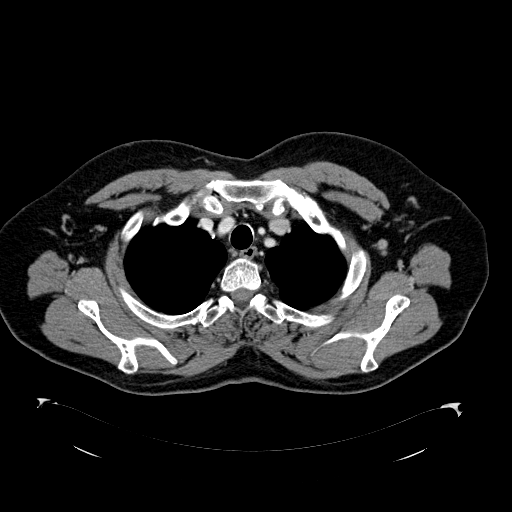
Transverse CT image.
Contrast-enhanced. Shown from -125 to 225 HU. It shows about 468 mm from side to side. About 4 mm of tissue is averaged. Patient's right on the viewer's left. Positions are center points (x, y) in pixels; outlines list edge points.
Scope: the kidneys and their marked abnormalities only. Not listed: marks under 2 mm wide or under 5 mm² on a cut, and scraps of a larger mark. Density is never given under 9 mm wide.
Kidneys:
The slice lies above the level of the kidneys, by roughly 23 cm; no kidney tissue is cut.